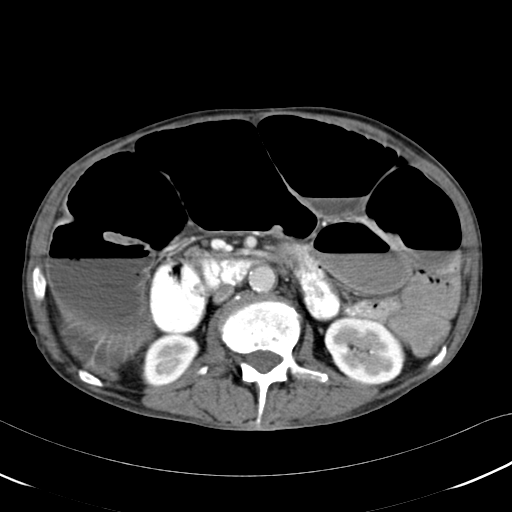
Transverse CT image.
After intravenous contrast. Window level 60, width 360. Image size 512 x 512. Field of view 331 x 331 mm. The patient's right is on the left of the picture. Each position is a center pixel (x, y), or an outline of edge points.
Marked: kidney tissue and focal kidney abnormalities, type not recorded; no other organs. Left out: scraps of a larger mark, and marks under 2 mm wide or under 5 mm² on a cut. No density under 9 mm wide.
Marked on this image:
Right kidney tissue: outline (172, 334) (181, 334) (184, 337) (188, 337) (195, 340) (199, 349) (196, 352) (186, 372) (176, 381) (170, 384) (165, 384) (163, 386) (151, 385) (145, 376) (146, 355) (155, 341) (161, 337), cut through its lower pole. Left kidney tissue: outline (343, 319) (372, 321) (380, 324) (389, 332) (397, 342) (404, 356) (402, 369) (399, 374) (381, 384) (361, 383) (349, 377) (335, 363) (330, 351) (328, 351) (328, 348) (326, 346) (326, 332) (334, 323); the slice crosses its lower pole.
No focal abnormality is recorded in either kidney on this cut.